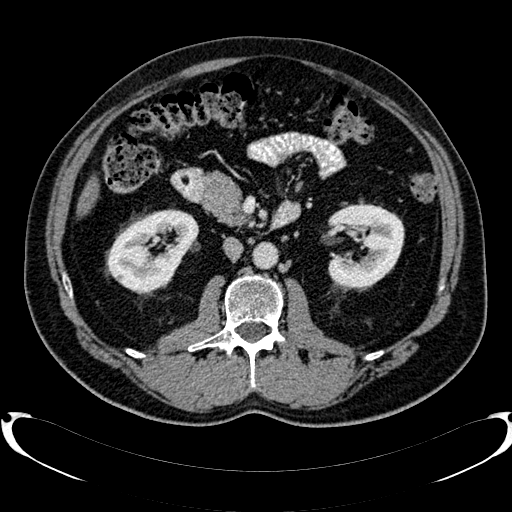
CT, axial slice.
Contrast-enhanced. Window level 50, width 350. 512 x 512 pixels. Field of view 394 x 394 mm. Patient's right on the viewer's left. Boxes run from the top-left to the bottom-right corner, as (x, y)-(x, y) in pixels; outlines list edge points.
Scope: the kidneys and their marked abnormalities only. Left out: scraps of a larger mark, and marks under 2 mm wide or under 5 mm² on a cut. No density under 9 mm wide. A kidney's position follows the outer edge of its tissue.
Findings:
The right renal parenchyma is at (107, 209)-(201, 294). Left kidney (328, 203)-(406, 289), at the level of its mid portion.
Lesion of the right kidney, posterolateral part, 6 x 4 mm, at (115, 274)-(124, 282).
No lesion is recorded in the left kidney on this cut.